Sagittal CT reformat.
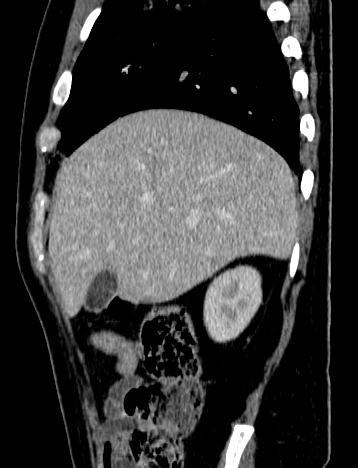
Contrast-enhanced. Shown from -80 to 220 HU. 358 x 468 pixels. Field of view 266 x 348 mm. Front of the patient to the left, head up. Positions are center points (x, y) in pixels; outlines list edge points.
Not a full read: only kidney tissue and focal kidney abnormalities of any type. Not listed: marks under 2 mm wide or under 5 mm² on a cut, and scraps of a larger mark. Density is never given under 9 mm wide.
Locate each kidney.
Right kidney tissue: outline (240, 268) (249, 268) (251, 270) (254, 270) (258, 275) (260, 286) (259, 308) (252, 316) (248, 325) (239, 335) (227, 341) (217, 341) (213, 339) (212, 336) (209, 334) (207, 326) (205, 324) (204, 306) (205, 299) (207, 297) (207, 292) (209, 287) (215, 281) (216, 278) (225, 274) (228, 270) (238, 270).
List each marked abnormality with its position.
The right kidney shows no marked focal lesion here.